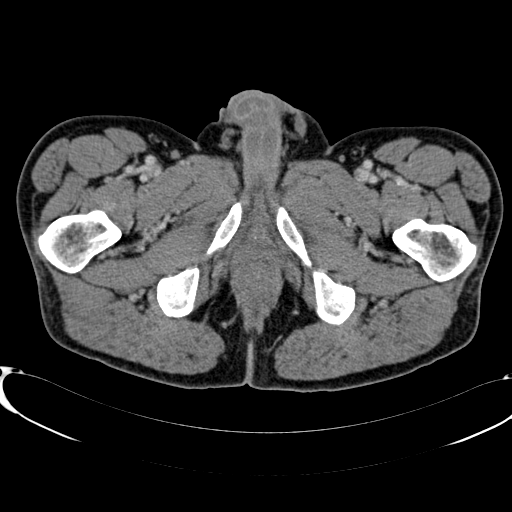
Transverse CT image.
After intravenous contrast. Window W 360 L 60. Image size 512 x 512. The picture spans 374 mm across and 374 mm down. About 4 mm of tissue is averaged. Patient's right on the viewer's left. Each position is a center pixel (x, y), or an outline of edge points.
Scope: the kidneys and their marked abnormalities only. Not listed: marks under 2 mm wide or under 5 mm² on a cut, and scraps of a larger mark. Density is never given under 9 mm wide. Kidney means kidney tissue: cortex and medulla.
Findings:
No kidney is on this slice, which lies roughly 24 cm below the level of the kidneys.